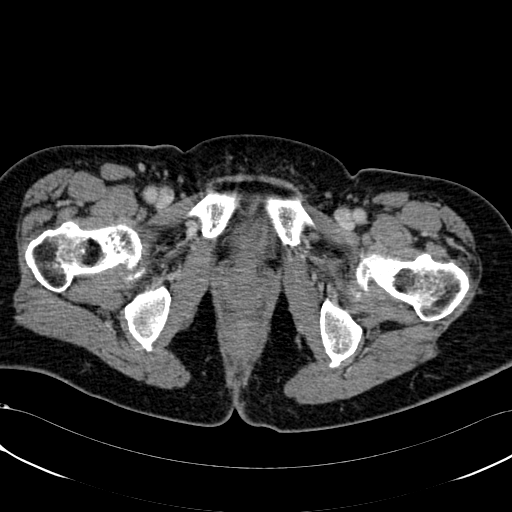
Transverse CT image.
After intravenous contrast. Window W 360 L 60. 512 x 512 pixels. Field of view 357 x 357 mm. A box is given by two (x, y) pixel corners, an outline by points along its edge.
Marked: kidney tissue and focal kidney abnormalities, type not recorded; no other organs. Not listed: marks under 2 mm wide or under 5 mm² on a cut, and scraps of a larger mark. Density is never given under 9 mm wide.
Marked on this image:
This slice is about 15 cm below the level of the kidneys and shows no kidney.